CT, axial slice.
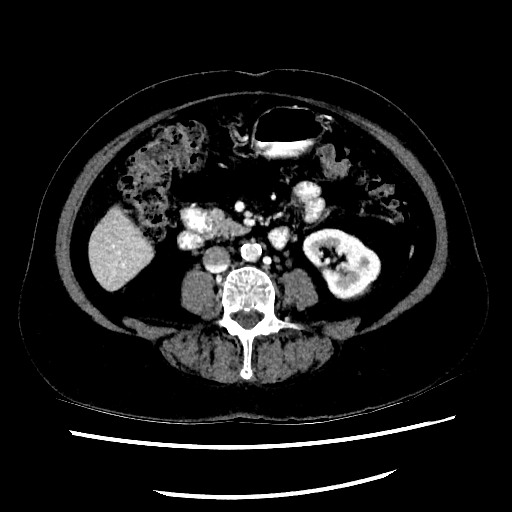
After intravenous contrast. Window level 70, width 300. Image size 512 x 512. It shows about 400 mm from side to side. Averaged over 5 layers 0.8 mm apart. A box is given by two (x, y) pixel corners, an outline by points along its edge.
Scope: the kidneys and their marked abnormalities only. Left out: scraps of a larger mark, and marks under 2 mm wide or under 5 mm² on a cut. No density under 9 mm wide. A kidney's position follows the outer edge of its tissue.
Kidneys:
This cut lies at the very end of the right kidney. Left kidney tissue: outline (324, 229) (337, 229) (356, 238) (361, 244) (370, 251) (372, 251) (378, 258) (379, 262) (381, 263) (381, 269) (377, 277) (370, 283) (363, 292) (352, 298) (343, 298) (334, 294) (329, 289) (327, 281) (323, 273) (328, 269) (336, 272) (339, 270) (339, 265) (348, 259) (344, 254) (339, 254) (334, 248) (329, 249) (325, 247) (323, 243) (320, 248) (322, 252) (321, 264) (315, 265) (309, 260) (305, 252) (303, 251) (304, 240) (312, 233).
No abnormality is recorded in the left kidney on this cut.